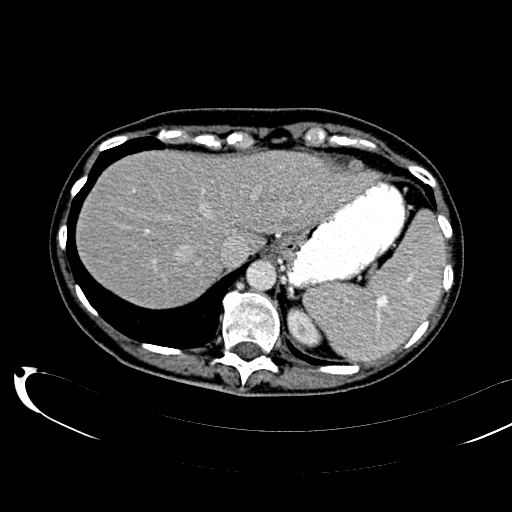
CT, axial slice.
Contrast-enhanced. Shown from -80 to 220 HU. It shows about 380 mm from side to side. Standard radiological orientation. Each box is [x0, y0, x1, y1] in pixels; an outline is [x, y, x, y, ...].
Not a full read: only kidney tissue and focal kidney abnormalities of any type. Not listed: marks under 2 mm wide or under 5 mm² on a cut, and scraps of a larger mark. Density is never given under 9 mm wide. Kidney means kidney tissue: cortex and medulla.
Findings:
The right kidney is not seen on this cut. Left kidney [286, 307, 323, 348], at the level of its upper pole.
No focal abnormality is marked in the left kidney on this image.